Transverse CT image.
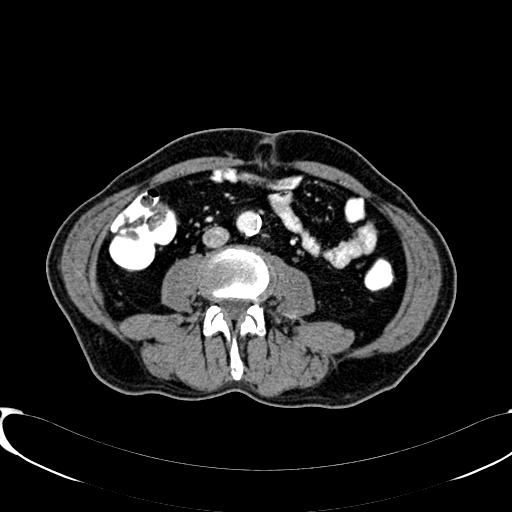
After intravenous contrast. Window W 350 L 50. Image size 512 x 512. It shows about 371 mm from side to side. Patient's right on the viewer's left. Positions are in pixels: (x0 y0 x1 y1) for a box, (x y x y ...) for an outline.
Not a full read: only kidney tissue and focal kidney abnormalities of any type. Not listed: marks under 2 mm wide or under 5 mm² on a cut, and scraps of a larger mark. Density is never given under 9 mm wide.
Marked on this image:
No kidney is on this slice, which lies less than 3 cm below the level of the kidneys.